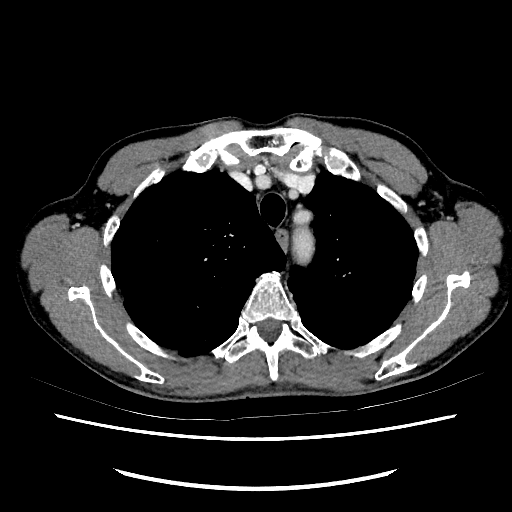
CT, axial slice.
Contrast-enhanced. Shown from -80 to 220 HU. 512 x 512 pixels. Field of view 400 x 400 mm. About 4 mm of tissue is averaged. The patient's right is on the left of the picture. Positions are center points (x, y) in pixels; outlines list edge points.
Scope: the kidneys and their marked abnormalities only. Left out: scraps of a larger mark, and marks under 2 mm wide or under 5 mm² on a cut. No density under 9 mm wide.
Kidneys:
The slice lies above the level of the kidneys, by roughly 21 cm; no kidney tissue is cut.